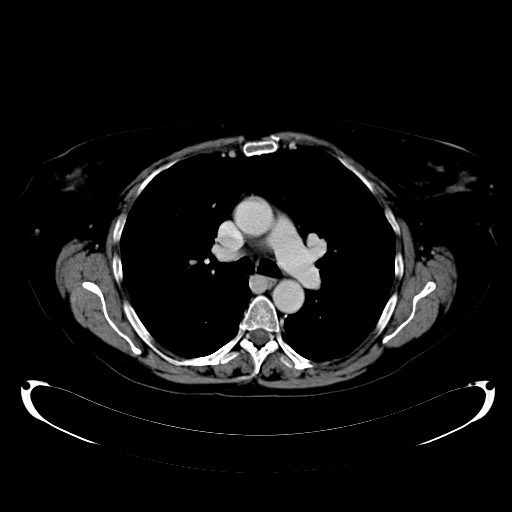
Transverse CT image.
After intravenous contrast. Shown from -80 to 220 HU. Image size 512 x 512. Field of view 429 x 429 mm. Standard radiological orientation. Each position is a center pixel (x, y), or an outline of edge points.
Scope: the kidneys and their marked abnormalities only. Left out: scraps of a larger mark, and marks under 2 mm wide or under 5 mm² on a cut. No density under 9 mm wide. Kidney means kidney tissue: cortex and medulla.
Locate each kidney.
This slice is roughly 15 cm above the level of the kidney and shows no kidney.
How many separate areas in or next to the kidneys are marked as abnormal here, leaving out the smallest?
None.